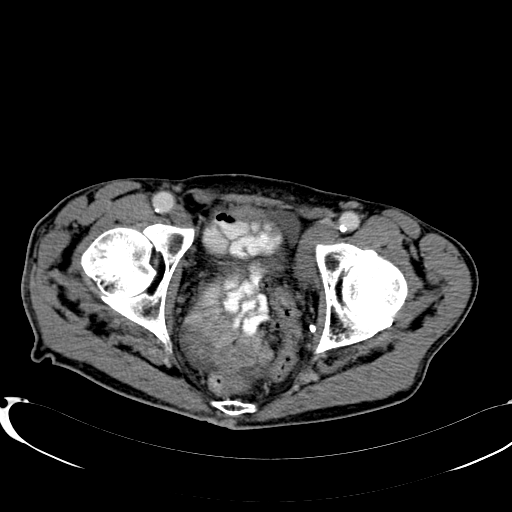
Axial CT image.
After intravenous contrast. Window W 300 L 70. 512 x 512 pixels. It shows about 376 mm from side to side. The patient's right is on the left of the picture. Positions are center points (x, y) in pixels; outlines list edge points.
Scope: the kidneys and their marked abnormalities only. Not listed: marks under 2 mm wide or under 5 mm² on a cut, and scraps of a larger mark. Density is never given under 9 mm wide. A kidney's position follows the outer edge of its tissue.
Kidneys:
The slice lies below the level of the kidneys, by about 18 cm; no kidney tissue is cut.